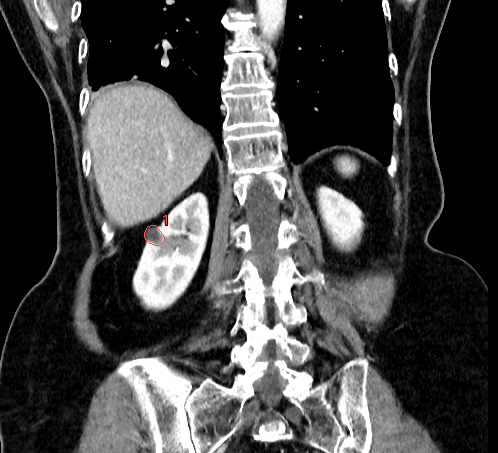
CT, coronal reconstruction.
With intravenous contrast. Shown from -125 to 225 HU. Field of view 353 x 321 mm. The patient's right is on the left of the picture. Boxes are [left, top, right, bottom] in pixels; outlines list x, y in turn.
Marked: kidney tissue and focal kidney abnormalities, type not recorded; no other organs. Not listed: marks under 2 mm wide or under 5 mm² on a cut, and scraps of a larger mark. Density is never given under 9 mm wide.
Right kidney tissue: outline [195, 193, 201, 193, 206, 198, 208, 213, 208, 230, 205, 251, 194, 273, 192, 281, 187, 286, 181, 296, 167, 306, 161, 308, 152, 308, 147, 305, 140, 296, 136, 294, 136, 289, 133, 283, 135, 272, 141, 262, 142, 255, 147, 245, 147, 241, 155, 244, 159, 244, 163, 240, 162, 236, 157, 230, 157, 227, 174, 208]. Left kidney tissue: outline [321, 187, 327, 187, 341, 194, 356, 205, 357, 209, 362, 214, 360, 219, 360, 230, 357, 240, 355, 244, 349, 248, 345, 248, 332, 240, 329, 230, 324, 223, 324, 215, 321, 212, 321, 208, 319, 205, 319, 195].
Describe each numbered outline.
1. The right kidney has a focal lesion of 14 x 10 mm, lateral part, mean about 10 HU, darker than the nearby kidney tissue (about 165 HU).